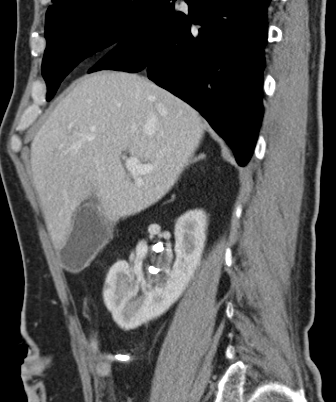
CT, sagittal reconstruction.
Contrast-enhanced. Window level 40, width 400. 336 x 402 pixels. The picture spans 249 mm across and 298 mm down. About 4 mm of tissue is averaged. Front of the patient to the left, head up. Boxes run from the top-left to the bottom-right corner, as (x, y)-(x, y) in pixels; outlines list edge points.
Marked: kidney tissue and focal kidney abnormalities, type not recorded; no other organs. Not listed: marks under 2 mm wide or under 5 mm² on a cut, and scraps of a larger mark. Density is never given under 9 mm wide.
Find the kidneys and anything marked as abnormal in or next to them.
Right kidney tissue: (101, 207)-(209, 332).
Right renal focal abnormality, at (103, 283)-(110, 290); under 5 mm on this cut.